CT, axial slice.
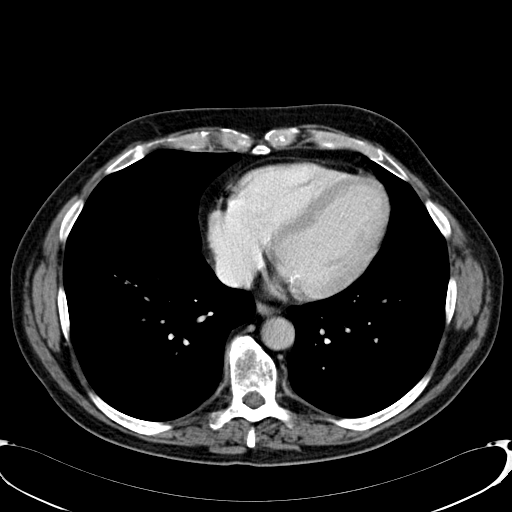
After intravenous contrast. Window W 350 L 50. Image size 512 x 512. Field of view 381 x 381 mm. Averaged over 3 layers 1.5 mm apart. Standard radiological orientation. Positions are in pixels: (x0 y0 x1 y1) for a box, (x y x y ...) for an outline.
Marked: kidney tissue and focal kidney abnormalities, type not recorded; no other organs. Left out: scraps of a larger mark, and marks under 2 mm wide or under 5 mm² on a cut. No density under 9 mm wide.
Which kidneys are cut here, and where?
The slice lies above the level of the kidneys, by roughly 11 cm; no kidney tissue is cut.
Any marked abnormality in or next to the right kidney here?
No.
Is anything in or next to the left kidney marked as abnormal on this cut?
No.